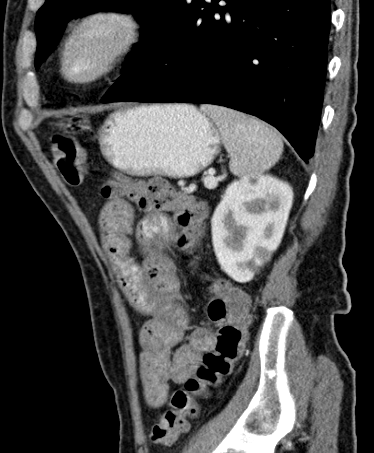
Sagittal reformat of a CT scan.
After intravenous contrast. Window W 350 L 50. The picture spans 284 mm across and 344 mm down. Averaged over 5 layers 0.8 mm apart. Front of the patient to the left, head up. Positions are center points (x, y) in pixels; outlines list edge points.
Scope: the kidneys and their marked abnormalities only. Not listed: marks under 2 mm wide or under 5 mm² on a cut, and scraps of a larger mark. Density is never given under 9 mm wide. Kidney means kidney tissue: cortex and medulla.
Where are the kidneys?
Left kidney tissue: outline (263, 175) (274, 177) (287, 183) (293, 190) (293, 204) (290, 210) (285, 232) (279, 247) (274, 252) (260, 251) (258, 253) (257, 257) (259, 259) (267, 260) (263, 268) (250, 281) (241, 283) (235, 281) (226, 274) (218, 262) (212, 242) (211, 221) (216, 207) (222, 199) (227, 188) (232, 183) (237, 179) (251, 177) (250, 182) (252, 184) (255, 184) (257, 181) (256, 177).
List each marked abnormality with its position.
- Lesion of the left kidney, posterior lower third, 9 by 8 mm, at center (253, 264).
- 6 by 5 mm lesion of the left kidney, at center (253, 181).
- Lesion of the left kidney, posterior lower third, 12 by 8 mm, at center (264, 254).